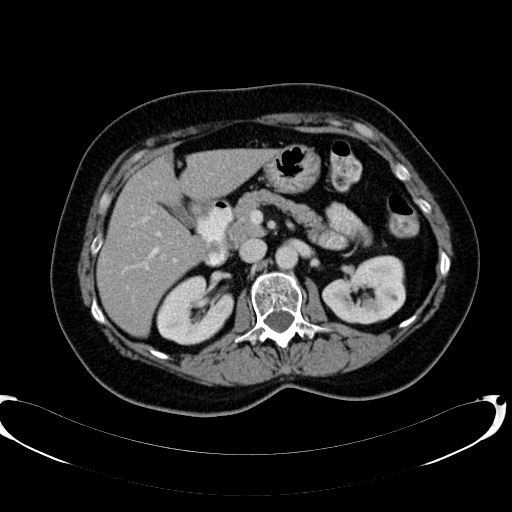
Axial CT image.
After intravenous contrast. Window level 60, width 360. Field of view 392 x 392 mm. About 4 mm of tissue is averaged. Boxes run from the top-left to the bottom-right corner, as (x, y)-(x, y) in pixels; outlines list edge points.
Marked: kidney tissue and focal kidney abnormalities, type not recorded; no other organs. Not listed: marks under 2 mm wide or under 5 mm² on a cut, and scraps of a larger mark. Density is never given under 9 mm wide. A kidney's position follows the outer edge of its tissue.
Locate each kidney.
Right kidney tissue: outline (193, 277) (202, 277) (205, 280) (205, 295) (202, 297) (201, 300) (198, 300) (194, 303) (191, 308) (191, 318) (196, 323) (208, 312) (213, 304) (215, 304) (222, 297) (222, 295) (231, 295) (232, 299) (234, 300) (234, 304) (232, 305) (232, 310) (229, 317) (227, 318) (221, 329) (214, 336) (206, 341) (196, 342) (195, 344) (180, 344) (179, 342) (168, 340) (162, 334) (160, 335) (158, 329) (158, 315) (159, 310) (161, 309) (163, 303) (165, 302) (167, 296) (170, 294) (171, 291) (180, 283); the slice crosses its mid portion. Left kidney tissue: outline (380, 256) (396, 257) (402, 265) (402, 269) (404, 270) (405, 288) (404, 304) (402, 305) (400, 310) (394, 313) (391, 317) (385, 320) (378, 321) (377, 323) (349, 323) (348, 321) (342, 320) (324, 302) (322, 298) (322, 291) (329, 283) (333, 281) (349, 281) (353, 277) (355, 270) (360, 265) (368, 260).
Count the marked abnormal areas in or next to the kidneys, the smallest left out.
None.
No focal lesion is recorded in either kidney on this cut.